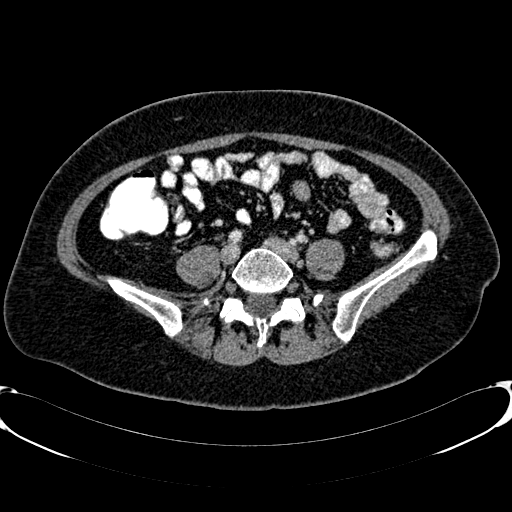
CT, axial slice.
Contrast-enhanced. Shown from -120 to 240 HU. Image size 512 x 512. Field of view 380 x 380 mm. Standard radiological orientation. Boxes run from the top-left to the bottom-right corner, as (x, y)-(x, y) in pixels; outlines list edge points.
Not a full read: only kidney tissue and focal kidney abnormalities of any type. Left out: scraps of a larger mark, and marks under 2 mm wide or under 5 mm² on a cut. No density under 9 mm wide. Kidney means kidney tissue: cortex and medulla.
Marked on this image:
No kidney is on this slice, which lies roughly 3 cm below the level of the kidney.